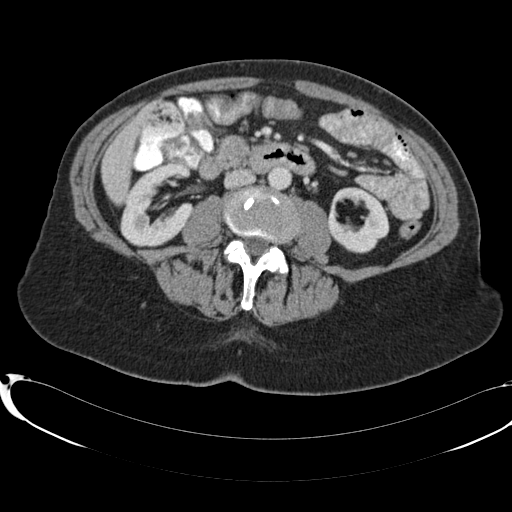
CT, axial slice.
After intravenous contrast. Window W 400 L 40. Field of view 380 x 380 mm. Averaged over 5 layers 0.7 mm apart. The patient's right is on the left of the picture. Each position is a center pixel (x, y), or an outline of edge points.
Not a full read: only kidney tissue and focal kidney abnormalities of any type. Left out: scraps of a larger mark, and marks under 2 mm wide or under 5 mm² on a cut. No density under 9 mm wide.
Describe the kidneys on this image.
Right kidney tissue: outline (168, 164) (172, 164) (173, 166) (184, 166) (189, 170) (189, 176) (167, 177) (166, 181) (164, 181) (156, 187) (154, 197) (152, 198) (150, 206) (148, 207) (146, 212) (148, 217) (150, 218) (150, 223) (153, 224) (159, 218) (165, 218) (170, 216) (183, 203) (190, 203) (190, 216) (187, 219) (183, 228) (174, 237) (162, 245) (157, 245) (156, 247) (140, 247) (139, 245) (132, 244) (125, 238) (123, 233) (121, 232) (121, 220) (123, 219) (124, 210) (127, 206) (127, 197) (129, 191) (143, 175) (155, 170) (156, 168) (167, 166); the slice crosses its mid portion. Left kidney tissue: outline (348, 188) (361, 189) (371, 194) (384, 207) (384, 211) (388, 218) (389, 229) (387, 235) (381, 238) (371, 250) (366, 252) (356, 252) (349, 250) (336, 241) (331, 233) (329, 225) (329, 218) (331, 213) (334, 213) (336, 219) (343, 224) (351, 224) (356, 227) (364, 224) (363, 217) (368, 213) (368, 211) (363, 207) (362, 202) (356, 203) (352, 202) (350, 199) (337, 200) (335, 198) (339, 191).
No focal abnormality is marked in either kidney on this image.